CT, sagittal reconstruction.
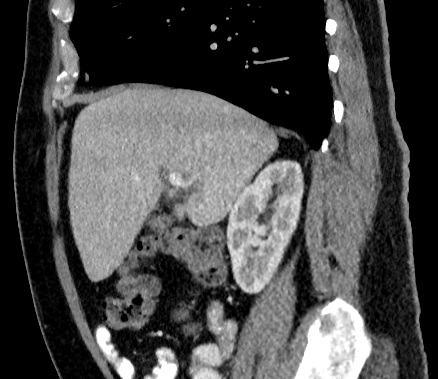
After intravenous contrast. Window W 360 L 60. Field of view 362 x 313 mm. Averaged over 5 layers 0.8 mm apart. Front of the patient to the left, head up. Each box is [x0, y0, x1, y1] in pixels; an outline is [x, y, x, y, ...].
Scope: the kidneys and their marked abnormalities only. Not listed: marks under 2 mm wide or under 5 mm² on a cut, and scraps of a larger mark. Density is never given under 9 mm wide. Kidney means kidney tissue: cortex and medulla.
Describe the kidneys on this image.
Right kidney tissue: outline [283, 159, 295, 161, 301, 167, 303, 176, 303, 193, 300, 219, 284, 251, 282, 259, 269, 283, 258, 293, 248, 294, 241, 290, 235, 279, 231, 261, 231, 254, 227, 243, 229, 217, 234, 204, 238, 197, 246, 188, 246, 186, 252, 182, 269, 165].
The right kidney shows no marked focal abnormality here.